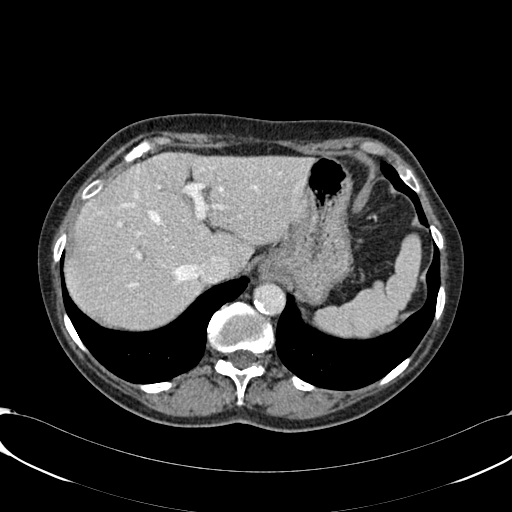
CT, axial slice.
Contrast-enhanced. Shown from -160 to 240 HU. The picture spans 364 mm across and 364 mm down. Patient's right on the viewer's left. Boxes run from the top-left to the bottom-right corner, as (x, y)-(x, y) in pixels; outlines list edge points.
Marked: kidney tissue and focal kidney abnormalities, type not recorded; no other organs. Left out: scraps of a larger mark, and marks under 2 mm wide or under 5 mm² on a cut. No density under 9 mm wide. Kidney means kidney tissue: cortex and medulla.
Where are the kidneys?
The slice lies above the level of the kidneys, by about 4 cm; no kidney tissue is cut.
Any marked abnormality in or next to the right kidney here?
No.
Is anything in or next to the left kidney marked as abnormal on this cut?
No.